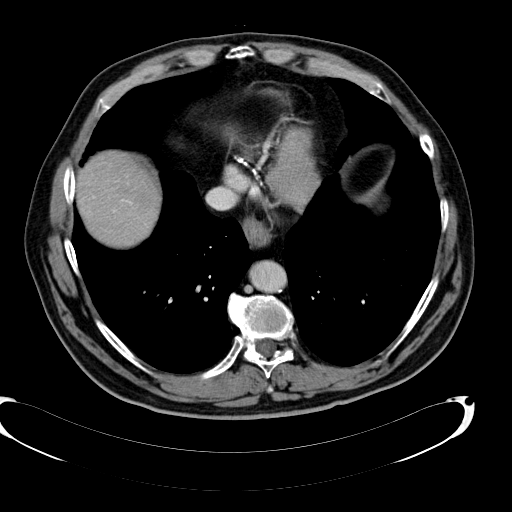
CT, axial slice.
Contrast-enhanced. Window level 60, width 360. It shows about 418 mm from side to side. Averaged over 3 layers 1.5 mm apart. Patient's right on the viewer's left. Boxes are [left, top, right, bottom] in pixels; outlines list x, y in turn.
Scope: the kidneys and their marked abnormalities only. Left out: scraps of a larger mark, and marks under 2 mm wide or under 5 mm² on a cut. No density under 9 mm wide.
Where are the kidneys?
The slice lies above the level of the kidneys, by about 8 cm; no kidney tissue is cut.
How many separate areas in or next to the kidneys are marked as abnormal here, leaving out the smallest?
None.